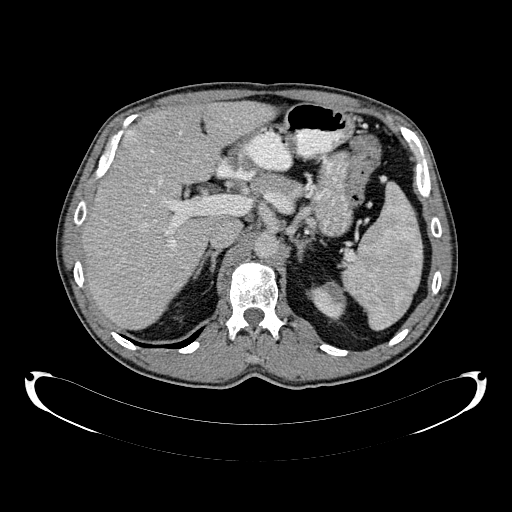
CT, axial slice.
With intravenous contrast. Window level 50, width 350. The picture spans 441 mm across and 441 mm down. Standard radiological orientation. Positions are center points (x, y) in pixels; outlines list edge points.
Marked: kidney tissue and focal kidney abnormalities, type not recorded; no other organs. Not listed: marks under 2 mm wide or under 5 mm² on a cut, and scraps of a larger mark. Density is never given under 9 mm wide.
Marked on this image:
The right kidney ends at about this level. Left kidney tissue: outline (324, 282) (328, 282) (326, 286) (326, 288) (333, 299) (339, 300) (343, 295) (347, 298) (345, 299) (346, 309) (339, 319) (330, 318) (322, 313) (315, 306) (314, 303) (311, 300) (310, 296) (311, 290) (315, 286), at the level of its upper third.
Focal abnormality of the left kidney, anterolateral part, 17 mm, at center (334, 291); about 40 HU inside, lower than the kidney tissue beside it (about 95 HU).